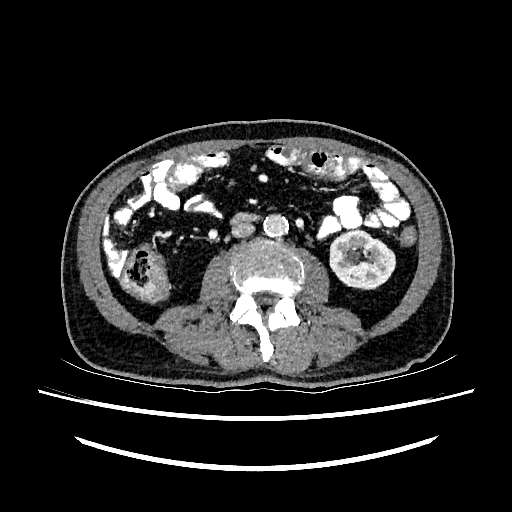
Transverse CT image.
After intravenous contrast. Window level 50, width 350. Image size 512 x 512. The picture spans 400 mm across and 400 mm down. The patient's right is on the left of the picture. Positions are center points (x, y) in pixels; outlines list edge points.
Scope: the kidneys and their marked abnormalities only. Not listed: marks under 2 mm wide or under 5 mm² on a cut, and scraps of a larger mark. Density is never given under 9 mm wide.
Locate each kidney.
No right kidney on this image. Left kidney tissue: outline (353, 230) (367, 232) (372, 238) (377, 239) (384, 244) (388, 245) (396, 254) (394, 273) (386, 284) (372, 290) (351, 288) (341, 282) (333, 273) (329, 261) (331, 243) (339, 236).
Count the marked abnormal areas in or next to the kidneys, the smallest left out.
None.
No lesion is recorded in the left kidney on this cut.